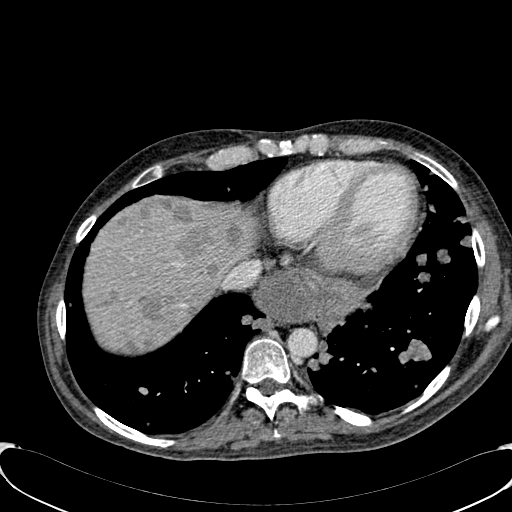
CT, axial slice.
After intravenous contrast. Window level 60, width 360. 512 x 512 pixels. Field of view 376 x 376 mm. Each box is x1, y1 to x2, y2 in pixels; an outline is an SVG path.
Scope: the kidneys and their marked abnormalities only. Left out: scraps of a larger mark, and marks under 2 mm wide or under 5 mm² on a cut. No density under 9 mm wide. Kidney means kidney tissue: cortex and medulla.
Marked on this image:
This slice is roughly 8 cm above the level of the kidneys and shows no kidney.